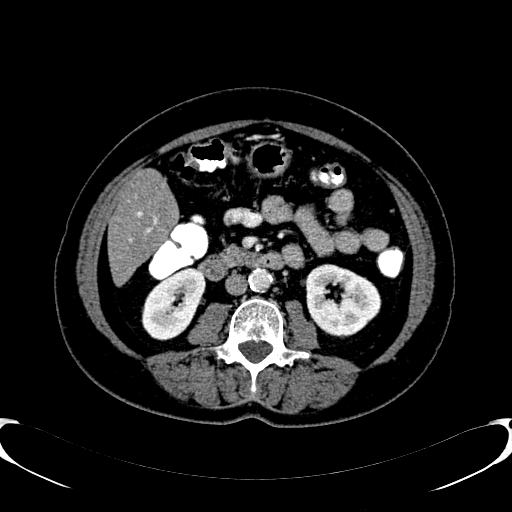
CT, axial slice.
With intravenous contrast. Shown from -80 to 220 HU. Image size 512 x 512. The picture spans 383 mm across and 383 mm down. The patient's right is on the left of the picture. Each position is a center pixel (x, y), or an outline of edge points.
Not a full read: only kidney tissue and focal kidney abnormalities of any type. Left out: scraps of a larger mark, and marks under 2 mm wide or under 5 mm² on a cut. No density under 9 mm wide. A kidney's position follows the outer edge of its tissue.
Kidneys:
Right kidney tissue: outline (185, 269) (195, 269) (203, 274) (205, 279) (205, 290) (199, 301) (194, 316) (188, 327) (178, 336) (166, 340) (155, 339) (148, 334) (142, 323) (142, 314) (145, 302) (149, 294) (157, 285) (167, 278). Left kidney tissue: outline (325, 264) (337, 265) (362, 276) (372, 282) (380, 293) (381, 307) (378, 313) (359, 332) (347, 336) (331, 335) (322, 330) (310, 315) (306, 303) (306, 280) (313, 269).
[{"finding": "focal lesion", "kidney": "left", "notes": "smaller than 5 mm in this plane", "location": "center (343, 337)"}]
The right kidney shows no marked focal lesion here.